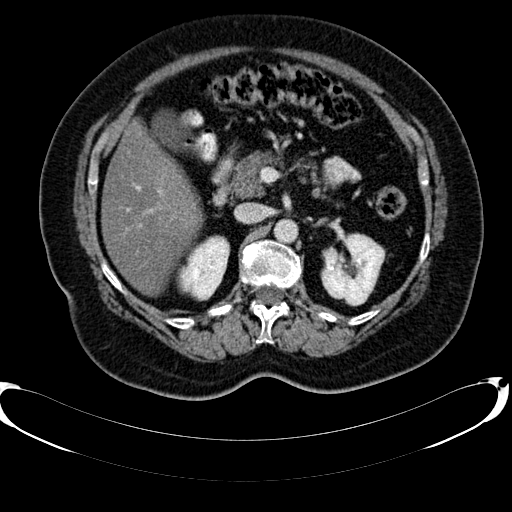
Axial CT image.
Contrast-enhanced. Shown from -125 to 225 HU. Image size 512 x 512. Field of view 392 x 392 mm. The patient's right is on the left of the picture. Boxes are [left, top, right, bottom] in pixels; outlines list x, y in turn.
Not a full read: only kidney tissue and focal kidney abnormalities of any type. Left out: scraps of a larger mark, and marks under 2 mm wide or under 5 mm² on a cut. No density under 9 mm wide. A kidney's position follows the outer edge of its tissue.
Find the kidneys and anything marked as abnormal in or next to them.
Right kidney tissue: [177, 235, 232, 302], at the level of its upper pole. Left kidney [319, 232, 387, 308], at the level of its mid portion.
No focal abnormality is marked in either kidney on this image.